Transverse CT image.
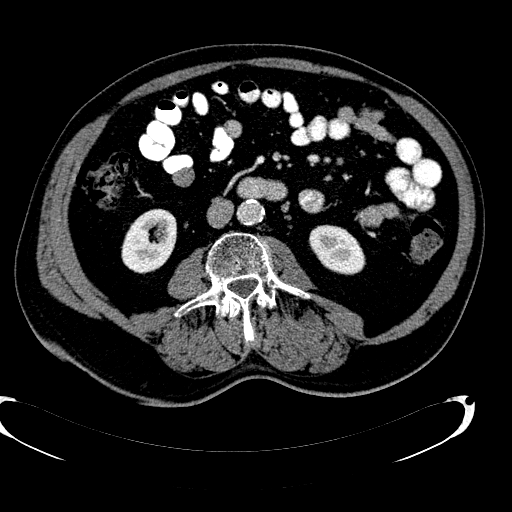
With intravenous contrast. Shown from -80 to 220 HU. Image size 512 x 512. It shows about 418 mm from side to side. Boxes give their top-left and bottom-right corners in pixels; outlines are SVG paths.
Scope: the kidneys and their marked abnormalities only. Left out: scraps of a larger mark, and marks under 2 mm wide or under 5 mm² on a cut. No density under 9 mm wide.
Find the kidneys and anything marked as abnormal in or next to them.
Right kidney x1=120 y1=207 x2=179 y2=275; the slice crosses its lower third. Left kidney tissue: x1=308 y1=223 x2=367 y2=276, at the level of its lower third.
No focal abnormality is marked in either kidney on this image.